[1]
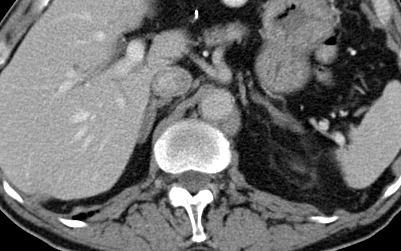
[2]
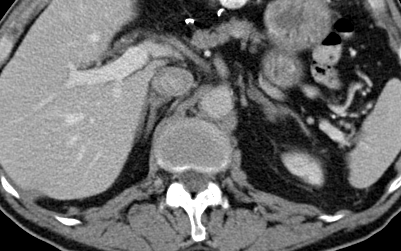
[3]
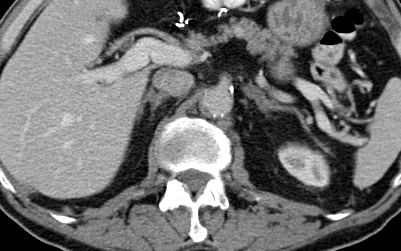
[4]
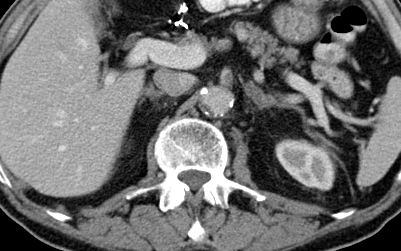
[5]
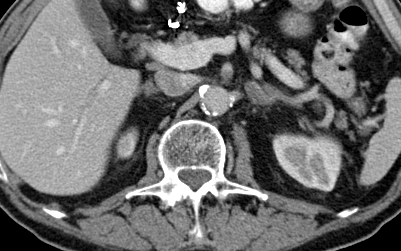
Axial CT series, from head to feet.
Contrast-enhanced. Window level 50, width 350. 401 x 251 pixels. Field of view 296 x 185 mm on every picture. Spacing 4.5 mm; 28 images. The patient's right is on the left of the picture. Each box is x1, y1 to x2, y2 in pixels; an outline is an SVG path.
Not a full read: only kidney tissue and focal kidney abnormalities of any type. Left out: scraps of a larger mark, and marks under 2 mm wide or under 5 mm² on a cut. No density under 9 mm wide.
Left kidney: first seen on image 2. Right kidney: first seen on image 5. Image 5: right kidney x1=115 y1=126 x2=140 y2=159 and left kidney x1=271 y1=131 x2=344 y2=193. No focal abnormality is marked on images 1 to 5.
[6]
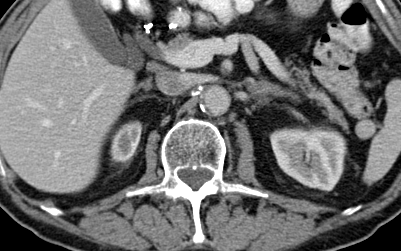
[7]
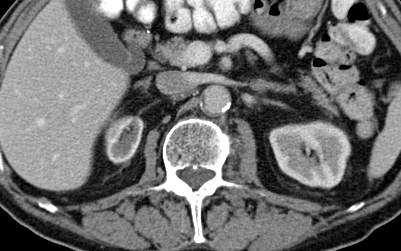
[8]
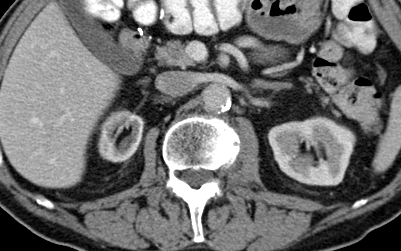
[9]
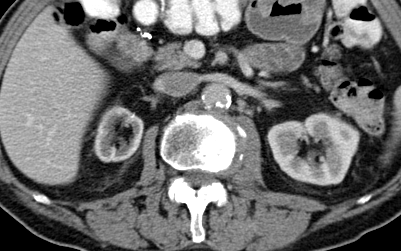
On image 7, right kidney x1=103 y1=115 x2=146 y2=165 and left kidney x1=267 y1=119 x2=352 y2=191. No focal abnormality is marked on images 6 to 9.
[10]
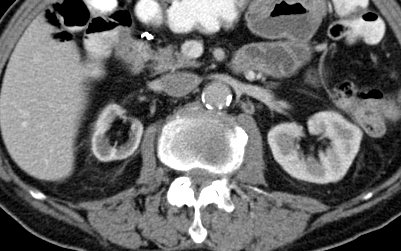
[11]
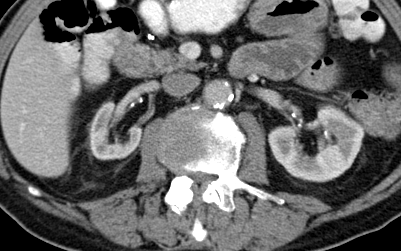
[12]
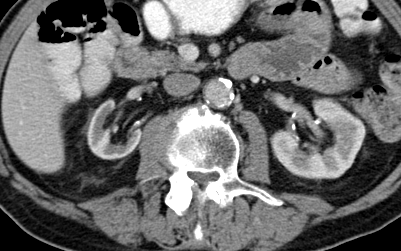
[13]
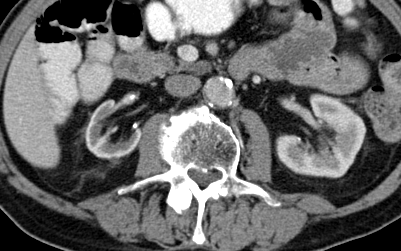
Image 12: right kidney x1=86 y1=98 x2=144 y2=162 and left kidney x1=270 y1=97 x2=368 y2=181. Images 10 to 13: no focal abnormality recorded.
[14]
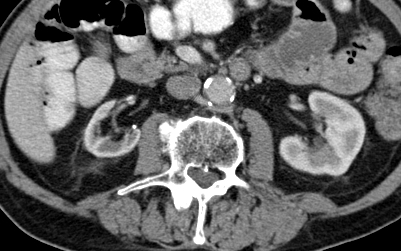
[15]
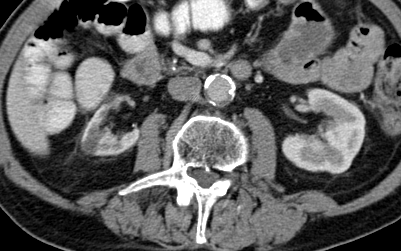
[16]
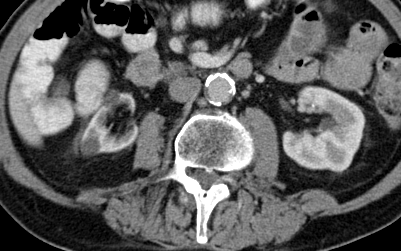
On image 16, right kidney outline M120 93H127L131 95L134 100L135 111L132 113L128 106L117 108L110 116L107 126L115 134H120L125 132L134 125L139 130L138 135L131 144L121 150L115 152L98 153L101 146V144L98 139L94 136H89L85 139L82 144V136L102 104L108 107H114L118 105L120 101Z and left kidney x1=281 y1=85 x2=368 y2=174. A focal abnormality on the right continues beyond image 16.
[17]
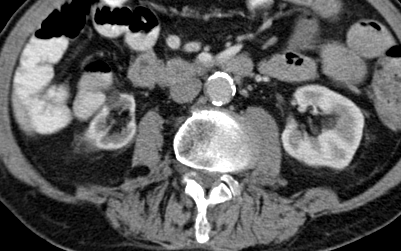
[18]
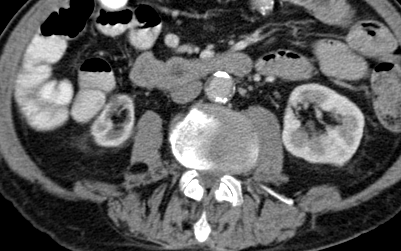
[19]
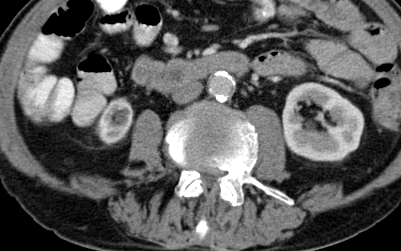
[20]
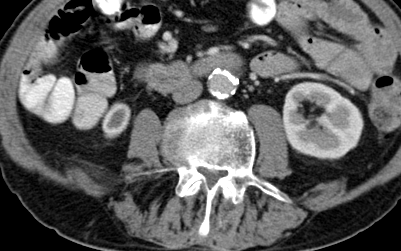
On image 18, right kidney x1=89 y1=93 x2=137 y2=150 and left kidney x1=280 y1=82 x2=366 y2=169. Focal abnormality of the right kidney, posterolateral part, at the junction of the lower pole and interpolar region, 17 x 13 mm, on images 15 to 17, widest on image 16 at x1=80 y1=135 x2=102 y2=158; average density 20 HU, near water density. The right kidney has a focal abnormality of 15 x 13 mm, anterior lower pole, on images 15 to 18, widest on image 16 at x1=101 y1=88 x2=121 y2=108; average density 15 HU, near water density.
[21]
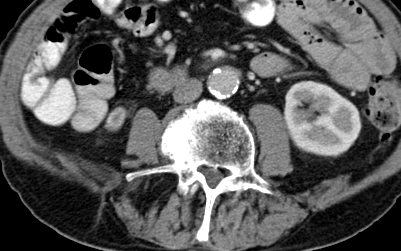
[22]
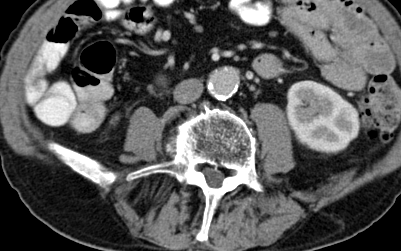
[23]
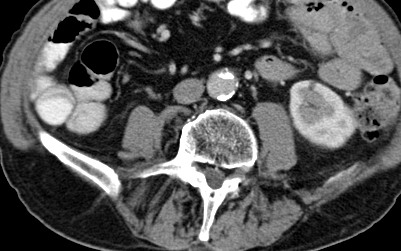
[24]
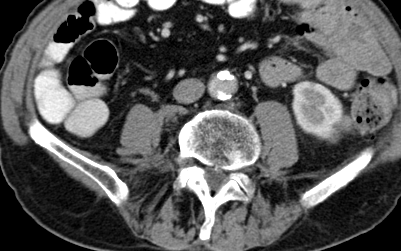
On image 24, left kidney x1=290 y1=80 x2=350 y2=145. 9 x 5 mm focal abnormality of the left kidney, anterior lower pole, seen from image 23 to 24; on image 23 it is at x1=307 y1=79 x2=318 y2=92. The right kidney ends on image 21.
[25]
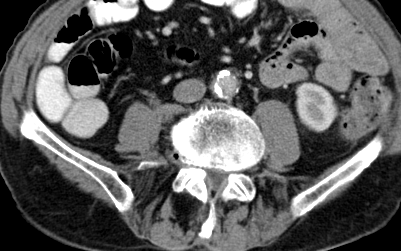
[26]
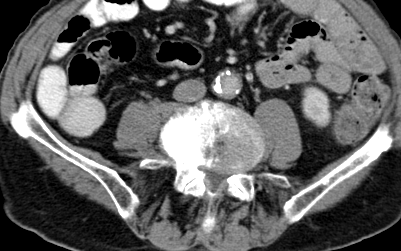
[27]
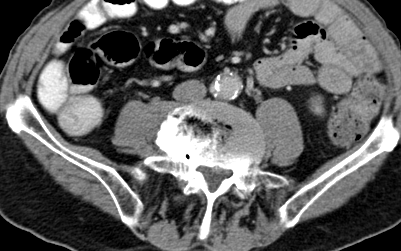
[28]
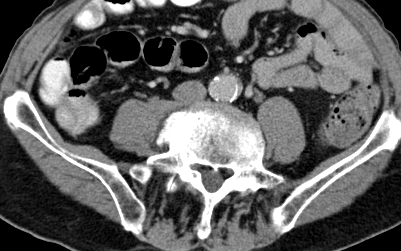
On image 26, left kidney x1=300 y1=85 x2=333 y2=128. The left kidney ends on image 27.
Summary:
Right kidney: about 8.5 cm long, about 50 mL of kidney tissue, two marked focal abnormalities.
The left kidney measures about 13 cm from pole to pole (tissue volume about 210 mL), with one marked focal abnormality.